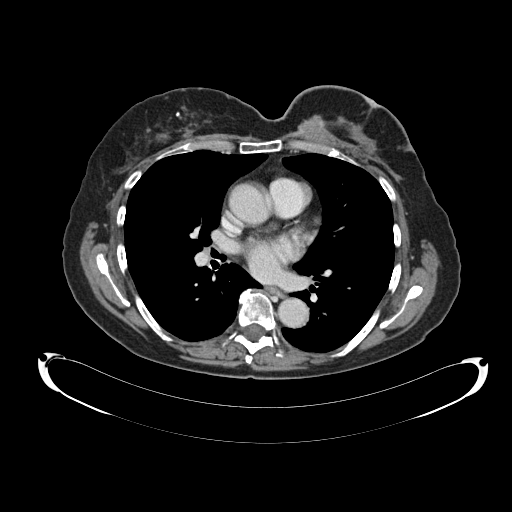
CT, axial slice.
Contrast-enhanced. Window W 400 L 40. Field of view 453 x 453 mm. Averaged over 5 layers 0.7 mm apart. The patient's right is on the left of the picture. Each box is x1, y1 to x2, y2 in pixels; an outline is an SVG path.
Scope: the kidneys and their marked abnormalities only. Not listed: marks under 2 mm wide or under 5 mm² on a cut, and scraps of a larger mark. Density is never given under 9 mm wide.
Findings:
The slice lies above the level of the kidneys, by about 13 cm; no kidney tissue is cut.